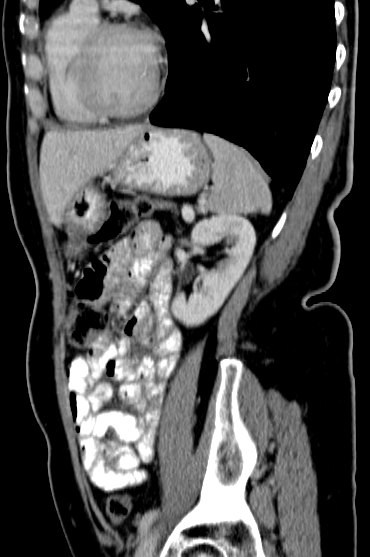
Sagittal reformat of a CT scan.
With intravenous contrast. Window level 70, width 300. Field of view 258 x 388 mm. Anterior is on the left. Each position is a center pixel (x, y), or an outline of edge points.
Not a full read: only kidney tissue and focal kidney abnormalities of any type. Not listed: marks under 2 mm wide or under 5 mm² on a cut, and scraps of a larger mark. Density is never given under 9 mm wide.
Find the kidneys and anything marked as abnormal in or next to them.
Left kidney tissue: outline (218, 215) (239, 215) (246, 218) (253, 226) (254, 231) (256, 233) (256, 245) (254, 247) (253, 254) (243, 275) (235, 285) (221, 308) (203, 323) (198, 325) (185, 325) (180, 322) (172, 312) (172, 302) (181, 294) (185, 296) (187, 300) (191, 295) (193, 295) (198, 289) (198, 285) (201, 281) (202, 276) (216, 267) (224, 259) (226, 256) (226, 250) (229, 247) (229, 245) (225, 239) (199, 246) (192, 240) (191, 234) (195, 226) (200, 222).
No abnormality is recorded in the left kidney on this cut.